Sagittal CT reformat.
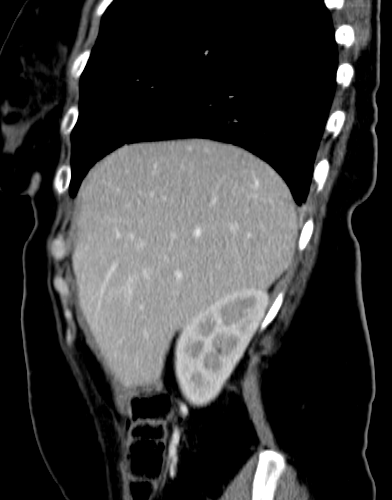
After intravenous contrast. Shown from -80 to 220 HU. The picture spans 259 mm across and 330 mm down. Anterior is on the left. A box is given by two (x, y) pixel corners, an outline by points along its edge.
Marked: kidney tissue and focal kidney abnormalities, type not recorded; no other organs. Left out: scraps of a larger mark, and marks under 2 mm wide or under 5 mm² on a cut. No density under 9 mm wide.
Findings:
Right kidney tissue: outline (242, 290) (262, 290) (267, 292) (268, 294) (265, 313) (259, 328) (245, 352) (244, 356) (223, 385) (219, 393) (210, 402) (200, 406) (193, 406) (187, 402) (183, 395) (175, 372) (177, 339) (187, 323) (197, 314) (219, 301) (227, 294).
No abnormality is recorded in the right kidney on this cut.